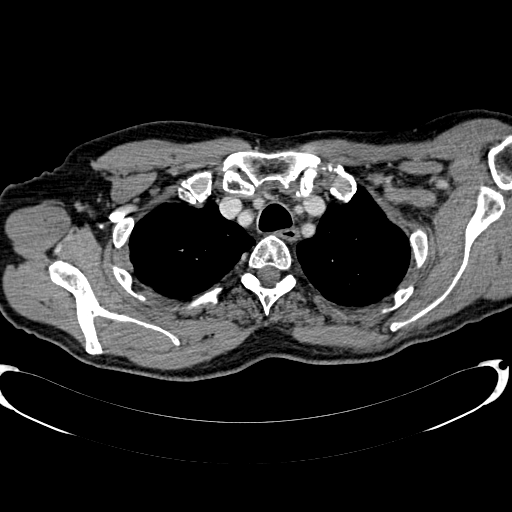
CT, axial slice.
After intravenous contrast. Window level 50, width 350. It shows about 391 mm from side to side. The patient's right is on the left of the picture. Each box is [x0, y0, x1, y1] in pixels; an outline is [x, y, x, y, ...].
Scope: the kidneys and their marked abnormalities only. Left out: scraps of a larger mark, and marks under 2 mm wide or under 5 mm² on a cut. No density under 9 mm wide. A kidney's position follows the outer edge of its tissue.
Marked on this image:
This slice is about 25 cm above the level of the kidneys and shows no kidney.